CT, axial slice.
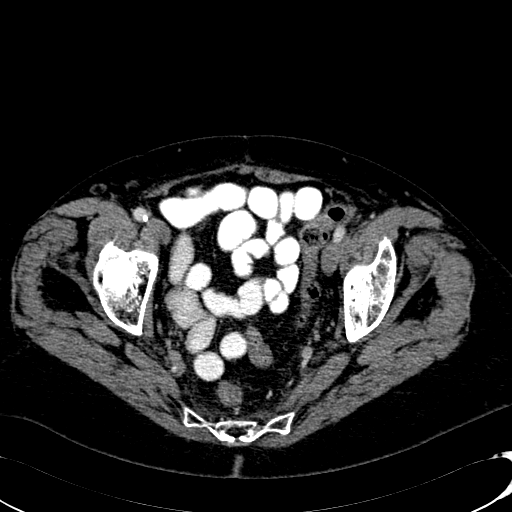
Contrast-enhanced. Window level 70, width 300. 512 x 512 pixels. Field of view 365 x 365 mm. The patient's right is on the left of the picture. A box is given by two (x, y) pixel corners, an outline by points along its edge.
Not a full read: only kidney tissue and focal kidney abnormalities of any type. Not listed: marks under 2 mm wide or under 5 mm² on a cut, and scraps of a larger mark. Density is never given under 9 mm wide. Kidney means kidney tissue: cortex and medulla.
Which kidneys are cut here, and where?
This slice is roughly 11 cm below the level of the kidneys and shows no kidney.
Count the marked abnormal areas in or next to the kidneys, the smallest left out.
None.